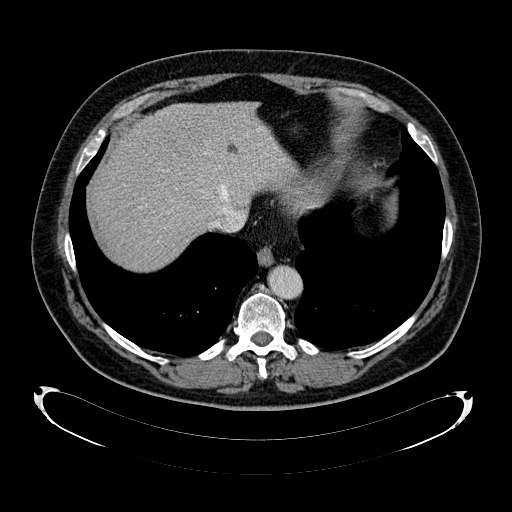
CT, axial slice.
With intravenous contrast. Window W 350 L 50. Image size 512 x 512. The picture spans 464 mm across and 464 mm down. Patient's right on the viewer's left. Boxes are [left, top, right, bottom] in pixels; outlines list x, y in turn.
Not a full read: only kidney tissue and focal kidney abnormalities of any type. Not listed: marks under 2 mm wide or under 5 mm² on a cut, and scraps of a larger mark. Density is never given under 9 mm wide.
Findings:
The slice lies above the level of the kidneys, by roughly 6 cm; no kidney tissue is cut.